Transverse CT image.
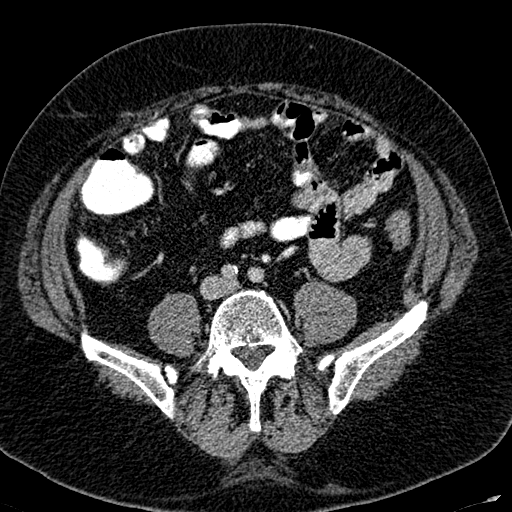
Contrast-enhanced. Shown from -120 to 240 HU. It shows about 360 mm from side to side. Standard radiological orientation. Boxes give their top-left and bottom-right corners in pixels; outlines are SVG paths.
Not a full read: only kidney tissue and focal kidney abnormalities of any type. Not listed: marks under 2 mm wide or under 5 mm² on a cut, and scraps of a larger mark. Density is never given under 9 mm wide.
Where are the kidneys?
This slice is about 4 cm below the level of the kidneys and shows no kidney.
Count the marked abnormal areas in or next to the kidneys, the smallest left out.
None.